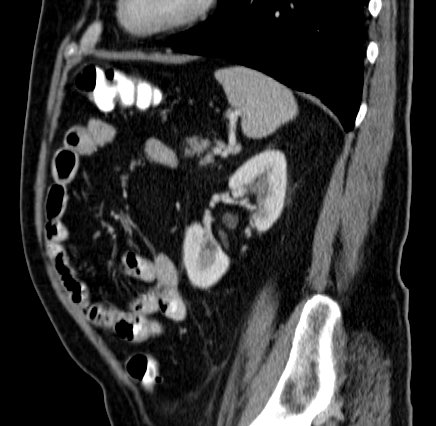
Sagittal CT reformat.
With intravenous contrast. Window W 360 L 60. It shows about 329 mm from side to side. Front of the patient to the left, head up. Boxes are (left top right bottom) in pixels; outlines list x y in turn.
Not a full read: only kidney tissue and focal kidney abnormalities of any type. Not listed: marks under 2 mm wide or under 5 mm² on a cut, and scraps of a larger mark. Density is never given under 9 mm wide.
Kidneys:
Left kidney tissue: in two parts, outline (193 223 200 223 203 228 203 231 211 239 215 239 229 258 229 266 225 274 218 282 206 290 196 287 192 284 188 278 188 274 185 269 183 261 184 236 187 228) and outline (268 147 277 149 285 155 287 188 285 203 280 216 272 227 263 233 259 233 254 225 252 218 253 208 256 203 256 196 251 192 248 193 245 196 232 193 229 190 229 179 231 175 243 163).
No focal abnormality is marked in the left kidney on this image.